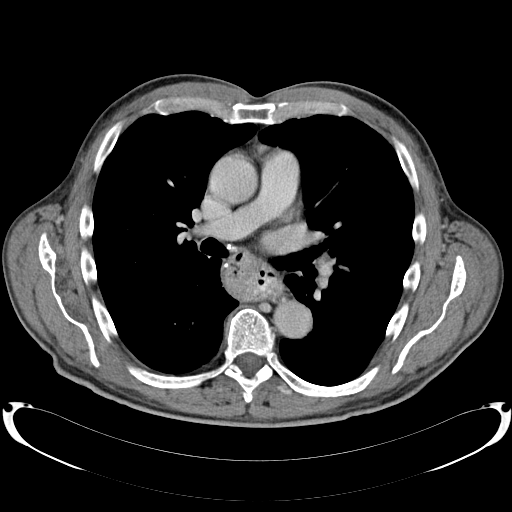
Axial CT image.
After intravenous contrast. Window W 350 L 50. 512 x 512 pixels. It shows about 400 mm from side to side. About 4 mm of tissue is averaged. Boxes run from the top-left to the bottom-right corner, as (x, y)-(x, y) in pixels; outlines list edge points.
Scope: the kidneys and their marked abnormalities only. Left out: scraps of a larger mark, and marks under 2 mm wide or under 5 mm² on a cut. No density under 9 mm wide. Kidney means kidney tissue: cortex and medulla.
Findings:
This slice is roughly 9 cm above the level of the kidneys and shows no kidney.